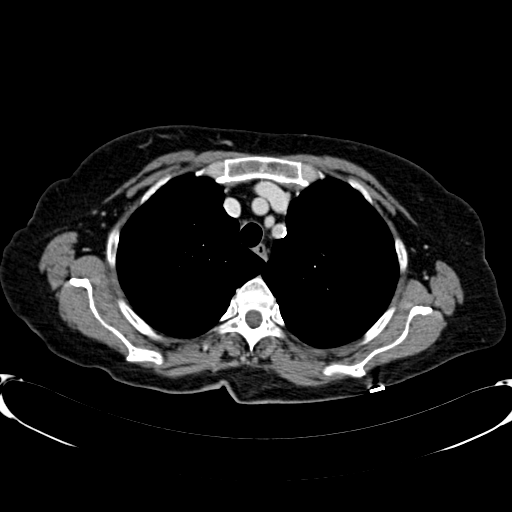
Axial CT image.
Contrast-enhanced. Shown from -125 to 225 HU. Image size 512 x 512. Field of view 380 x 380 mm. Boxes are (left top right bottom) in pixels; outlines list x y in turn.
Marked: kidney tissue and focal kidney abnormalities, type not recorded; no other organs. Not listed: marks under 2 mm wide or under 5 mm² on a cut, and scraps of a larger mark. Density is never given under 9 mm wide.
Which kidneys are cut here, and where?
The slice lies above the level of the kidney, by roughly 25 cm; no kidney tissue is cut.
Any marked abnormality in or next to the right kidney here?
No.
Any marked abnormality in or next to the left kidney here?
No.